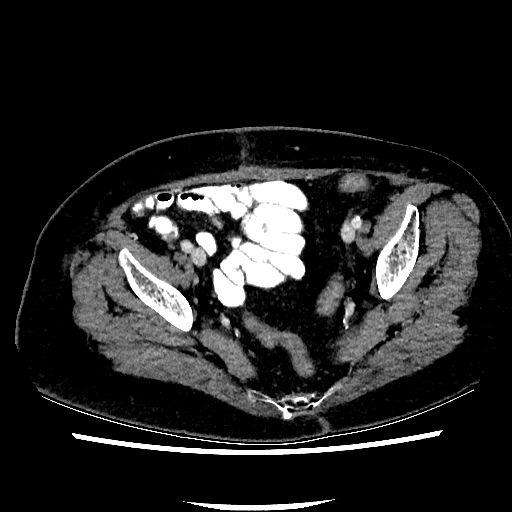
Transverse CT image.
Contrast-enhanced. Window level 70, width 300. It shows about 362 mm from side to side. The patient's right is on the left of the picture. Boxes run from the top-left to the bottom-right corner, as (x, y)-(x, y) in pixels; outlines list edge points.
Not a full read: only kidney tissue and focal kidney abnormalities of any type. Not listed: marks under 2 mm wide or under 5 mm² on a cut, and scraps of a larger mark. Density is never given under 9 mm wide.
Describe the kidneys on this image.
No kidney is on this slice, which lies about 11 cm below the level of the kidneys.